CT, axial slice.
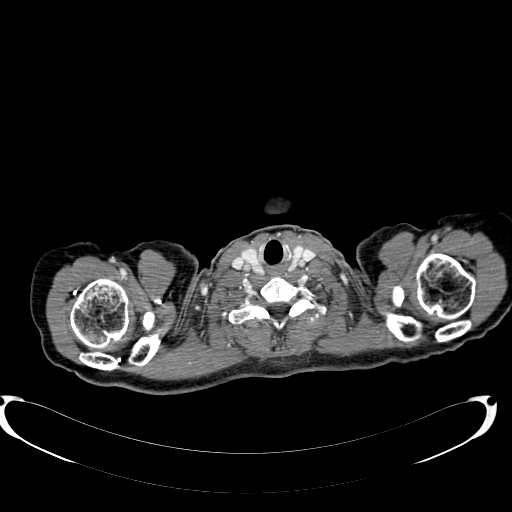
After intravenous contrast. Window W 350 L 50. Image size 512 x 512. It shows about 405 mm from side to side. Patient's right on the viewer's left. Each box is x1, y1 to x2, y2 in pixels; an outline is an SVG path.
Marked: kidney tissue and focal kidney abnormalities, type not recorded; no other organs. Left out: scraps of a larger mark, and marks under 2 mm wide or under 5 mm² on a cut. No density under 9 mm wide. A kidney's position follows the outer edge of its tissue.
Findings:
No kidney is on this slice, which lies roughly 28 cm above the level of the kidney.